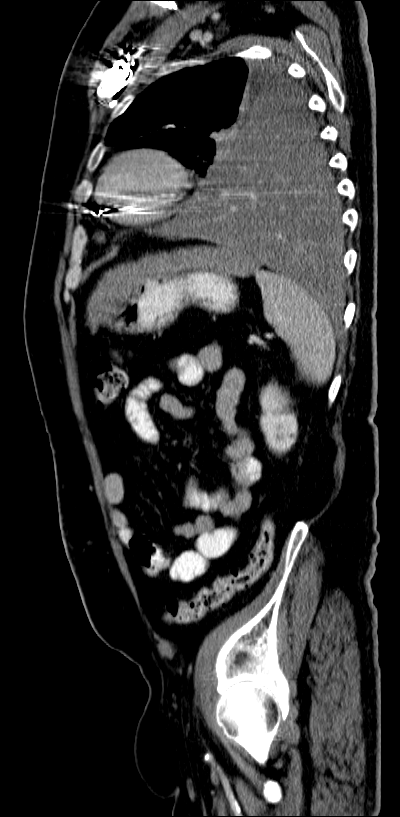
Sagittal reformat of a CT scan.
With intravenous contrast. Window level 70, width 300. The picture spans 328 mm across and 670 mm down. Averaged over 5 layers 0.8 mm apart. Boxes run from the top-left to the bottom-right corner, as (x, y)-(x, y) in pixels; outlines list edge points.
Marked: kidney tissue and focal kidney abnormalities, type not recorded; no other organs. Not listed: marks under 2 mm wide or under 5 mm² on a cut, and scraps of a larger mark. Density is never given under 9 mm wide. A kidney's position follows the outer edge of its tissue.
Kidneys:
Left kidney tissue: (259, 384)-(300, 456).
- Lesion of the left kidney, at (289, 432)-(297, 439); smaller than 5 mm in this plane.